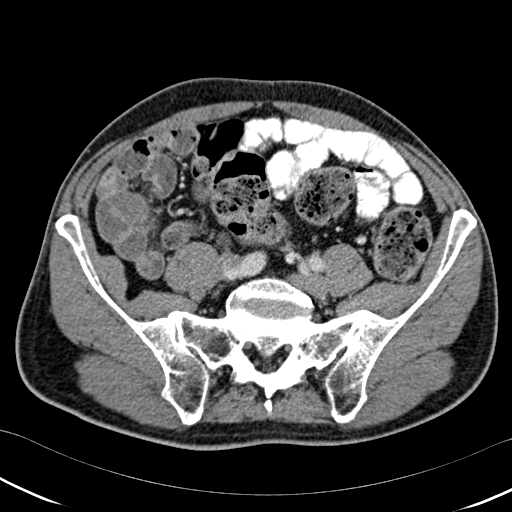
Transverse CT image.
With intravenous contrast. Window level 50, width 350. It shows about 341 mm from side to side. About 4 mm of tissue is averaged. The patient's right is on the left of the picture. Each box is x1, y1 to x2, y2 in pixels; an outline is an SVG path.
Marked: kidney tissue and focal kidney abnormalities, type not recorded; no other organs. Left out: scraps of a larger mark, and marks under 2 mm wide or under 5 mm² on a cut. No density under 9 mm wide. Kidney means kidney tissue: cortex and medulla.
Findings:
The slice lies below the level of the kidneys, by about 8 cm; no kidney tissue is cut.